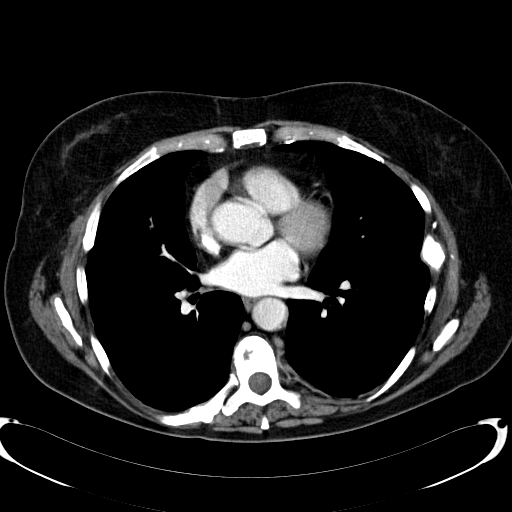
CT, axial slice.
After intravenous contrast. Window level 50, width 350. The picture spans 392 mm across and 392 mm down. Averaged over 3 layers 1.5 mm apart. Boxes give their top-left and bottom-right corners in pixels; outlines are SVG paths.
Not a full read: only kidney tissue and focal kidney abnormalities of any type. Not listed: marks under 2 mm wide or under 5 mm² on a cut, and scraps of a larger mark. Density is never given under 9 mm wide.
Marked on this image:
This slice is about 13 cm above the level of the kidneys and shows no kidney.